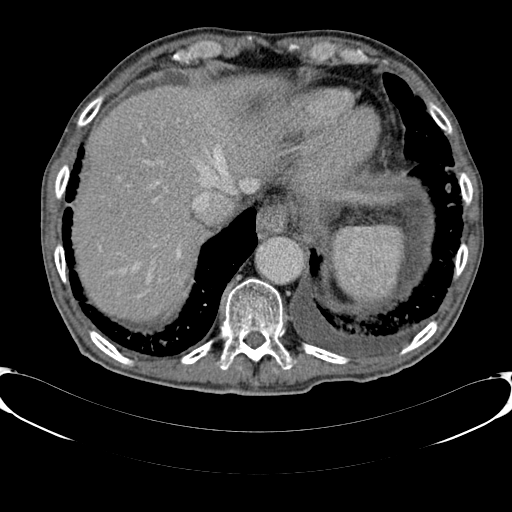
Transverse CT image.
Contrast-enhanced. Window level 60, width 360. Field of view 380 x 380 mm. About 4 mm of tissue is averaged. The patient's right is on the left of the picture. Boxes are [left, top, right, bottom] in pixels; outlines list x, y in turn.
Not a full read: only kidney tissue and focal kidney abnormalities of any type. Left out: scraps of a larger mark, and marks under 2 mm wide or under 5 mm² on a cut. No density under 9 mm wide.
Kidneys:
This slice is less than 3 cm above the level of the kidneys and shows no kidney.